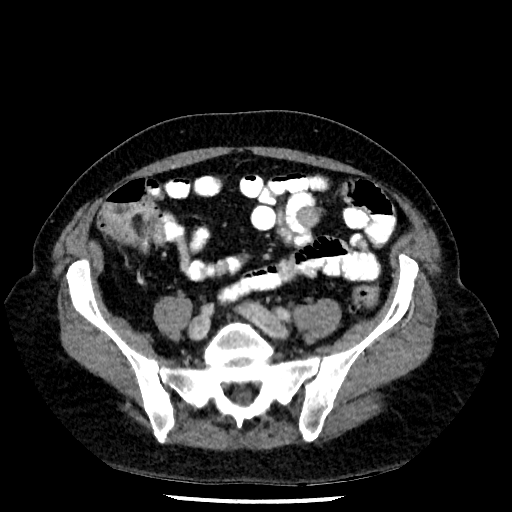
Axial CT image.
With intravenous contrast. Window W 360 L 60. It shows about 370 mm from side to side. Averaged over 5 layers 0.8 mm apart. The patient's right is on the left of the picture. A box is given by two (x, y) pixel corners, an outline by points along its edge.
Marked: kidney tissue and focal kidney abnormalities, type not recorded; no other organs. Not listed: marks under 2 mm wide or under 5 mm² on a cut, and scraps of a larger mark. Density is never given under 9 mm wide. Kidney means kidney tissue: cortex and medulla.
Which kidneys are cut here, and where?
This slice is roughly 4 cm below the level of the kidneys and shows no kidney.
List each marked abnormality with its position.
None.